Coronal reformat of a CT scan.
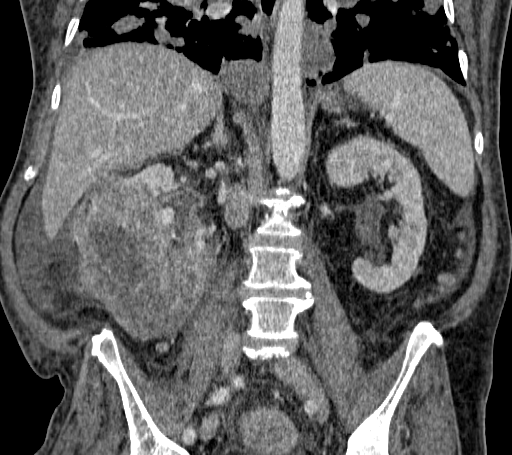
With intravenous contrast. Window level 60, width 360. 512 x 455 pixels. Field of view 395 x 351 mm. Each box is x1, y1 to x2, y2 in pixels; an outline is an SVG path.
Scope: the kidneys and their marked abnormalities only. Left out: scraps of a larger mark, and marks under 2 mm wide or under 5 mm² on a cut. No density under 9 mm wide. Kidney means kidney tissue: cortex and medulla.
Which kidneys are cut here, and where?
Right kidney tissue: in two parts, outline M154 163H164L168 165L174 172V180L166 189H162L158 194L157 197L162 202L163 206L146 202L141 195L146 193H145L146 190L141 187L130 185L129 183V177H132L149 165H152Z and outline M173 217H177L180 222L189 229H199L201 231H208L209 232L206 237L204 236H179L177 235L178 232L177 228L179 226V225L178 224H173L172 222Z. The left renal parenchyma is at x1=325 y1=135 x2=430 y2=296.
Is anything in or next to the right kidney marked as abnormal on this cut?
Yes. The right kidney has a focal lesion of 13.6 x 11.5 cm, outline M110 171H118L123 175L129 177V181L132 185H136L138 187H143L147 189L145 192L147 194L142 196L147 202H151L159 206H170L173 208L175 217L172 219V221L175 224H180L177 229L178 235H204V241L200 246L201 247H203L206 243H211L219 247V255L215 262L217 266L214 269L218 272V276L211 281L215 284L203 292L208 294L201 303L204 306L201 311L195 313L188 321H185L184 327L178 331L175 336H160L158 338H148L146 340H142L140 338H132L124 328L118 324V322L105 309L103 305H96L95 300L88 297L80 296L76 293L78 289L75 288L74 284L80 279L82 273L79 268L80 264L78 262L81 257L80 249L73 241V237L71 235V231L74 229L72 227L75 219L74 216L79 208V204L91 201L89 200L96 181L102 175Z; average density 50 HU.
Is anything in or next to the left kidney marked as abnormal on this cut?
None to list on this cut.